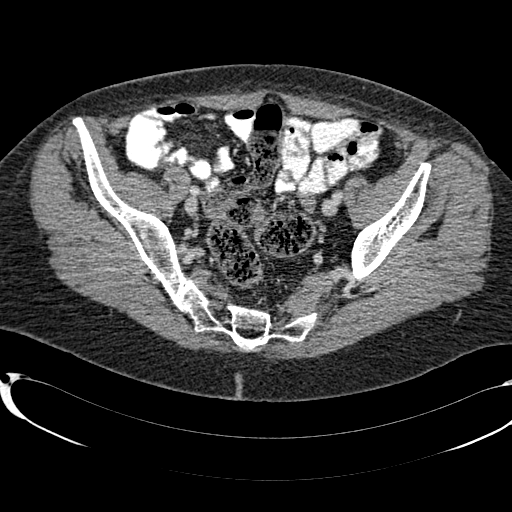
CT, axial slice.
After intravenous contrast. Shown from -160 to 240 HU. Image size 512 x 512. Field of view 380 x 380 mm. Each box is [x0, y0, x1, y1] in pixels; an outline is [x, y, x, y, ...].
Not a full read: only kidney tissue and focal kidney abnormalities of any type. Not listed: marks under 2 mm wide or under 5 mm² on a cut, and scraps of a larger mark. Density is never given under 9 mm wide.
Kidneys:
No kidney is on this slice, which lies about 7 cm below the level of the kidneys.